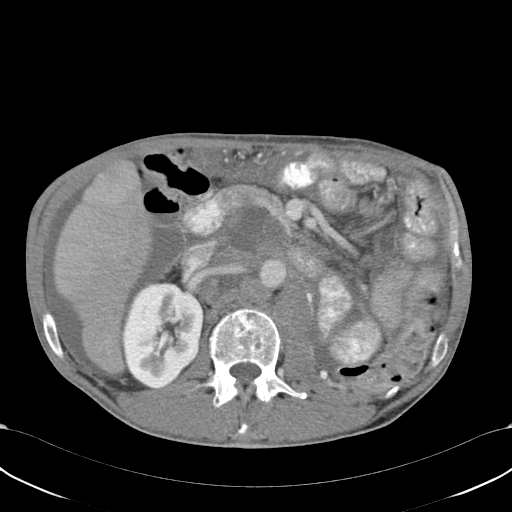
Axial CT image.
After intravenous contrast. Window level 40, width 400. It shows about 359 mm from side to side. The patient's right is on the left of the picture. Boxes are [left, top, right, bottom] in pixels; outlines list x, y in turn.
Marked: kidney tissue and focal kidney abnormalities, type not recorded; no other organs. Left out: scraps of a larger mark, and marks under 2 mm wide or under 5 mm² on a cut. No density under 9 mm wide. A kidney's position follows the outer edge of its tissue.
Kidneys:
Right kidney [121, 282, 205, 390]. There is no left kidney.
No abnormality is recorded in the right kidney on this cut.